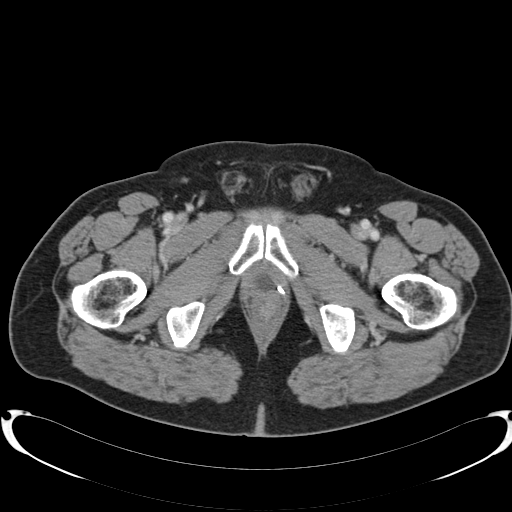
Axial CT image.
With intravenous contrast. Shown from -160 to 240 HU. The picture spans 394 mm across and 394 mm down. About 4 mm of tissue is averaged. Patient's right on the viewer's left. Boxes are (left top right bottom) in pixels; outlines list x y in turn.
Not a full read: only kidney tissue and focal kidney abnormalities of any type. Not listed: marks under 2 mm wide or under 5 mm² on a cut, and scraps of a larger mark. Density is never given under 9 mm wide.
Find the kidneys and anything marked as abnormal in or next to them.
This slice is roughly 21 cm below the level of the kidneys and shows no kidney.